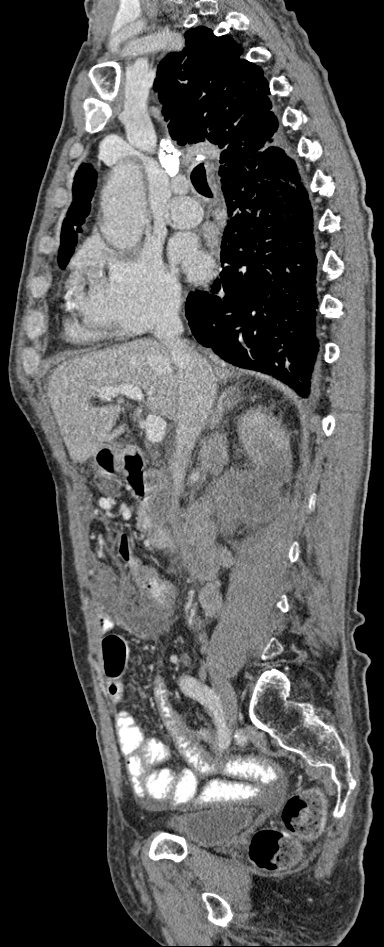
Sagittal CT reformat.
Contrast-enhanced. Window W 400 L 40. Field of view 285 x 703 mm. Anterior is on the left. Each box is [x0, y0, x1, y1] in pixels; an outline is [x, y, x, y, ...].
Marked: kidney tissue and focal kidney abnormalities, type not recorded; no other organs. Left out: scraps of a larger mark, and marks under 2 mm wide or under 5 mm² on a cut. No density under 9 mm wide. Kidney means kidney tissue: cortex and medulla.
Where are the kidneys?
Right kidney tissue: in two parts, [214, 498, 238, 523] and outline [252, 414, 257, 414, 261, 417, 268, 418, 276, 422, 283, 429, 289, 438, 289, 443, 292, 453, 287, 454, 281, 451, 268, 451, 263, 456, 265, 457, 264, 460, 258, 461, 246, 468, 242, 468, 248, 458, 249, 453, 244, 448, 243, 442, 238, 438, 238, 432, 243, 418, 247, 415].
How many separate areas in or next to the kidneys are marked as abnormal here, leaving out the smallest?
One.
6.4 x 4.8 cm abnormality of the right kidney, outline [267, 451, 283, 451, 291, 454, 291, 464, 284, 475, 287, 479, 281, 488, 280, 495, 275, 502, 278, 512, 271, 517, 265, 520, 260, 520, 258, 522, 237, 522, 228, 512, 229, 504, 223, 495, 222, 489, 223, 475, 231, 470, 244, 468, 251, 463, 264, 459, 265, 458, 263, 454]; average density 30 HU.